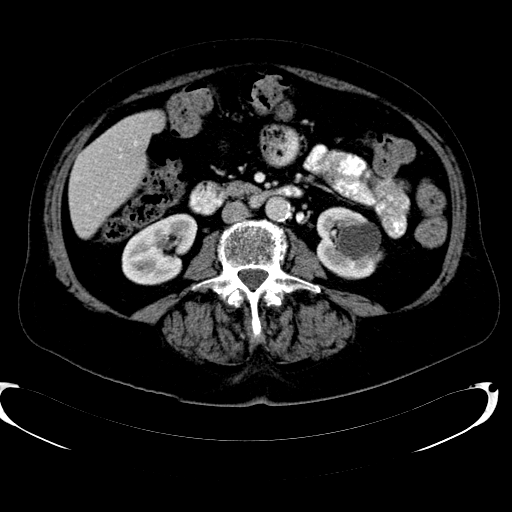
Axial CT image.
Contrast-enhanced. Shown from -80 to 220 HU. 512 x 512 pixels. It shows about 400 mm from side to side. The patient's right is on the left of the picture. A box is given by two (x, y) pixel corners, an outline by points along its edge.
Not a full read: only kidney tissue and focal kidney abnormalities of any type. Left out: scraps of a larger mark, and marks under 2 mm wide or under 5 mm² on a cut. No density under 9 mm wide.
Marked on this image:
Right kidney tissue: (120, 212)-(200, 286). Left kidney tissue: outline (333, 207) (342, 207) (353, 211) (364, 216) (367, 221) (360, 224) (349, 225) (339, 233) (337, 227) (334, 227) (331, 229) (332, 230) (335, 230) (335, 234) (333, 233) (331, 236) (332, 238) (335, 241) (338, 241) (338, 247) (345, 257) (351, 260) (358, 260) (367, 256) (376, 261) (382, 257) (382, 254) (378, 252) (379, 245) (384, 248) (385, 258) (382, 263) (373, 273) (364, 278) (350, 279) (341, 277) (329, 270) (318, 258) (318, 246) (322, 239) (317, 232) (317, 220) (325, 210) (331, 209).
| Finding | Site and notes | Size | Density | Location |
|---|---|---|---|---|
| focal abnormality, left kidney | lateral part | 38 mm | about 10 HU inside, darker than the nearby kidney tissue (about 95 HU) | (337, 221)-(383, 262) |
The right kidney shows no marked focal abnormality here.